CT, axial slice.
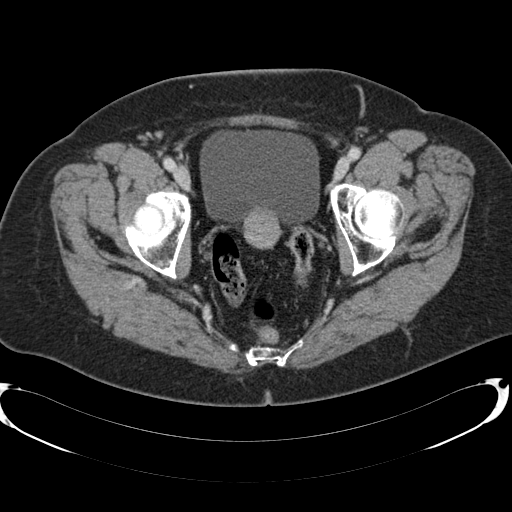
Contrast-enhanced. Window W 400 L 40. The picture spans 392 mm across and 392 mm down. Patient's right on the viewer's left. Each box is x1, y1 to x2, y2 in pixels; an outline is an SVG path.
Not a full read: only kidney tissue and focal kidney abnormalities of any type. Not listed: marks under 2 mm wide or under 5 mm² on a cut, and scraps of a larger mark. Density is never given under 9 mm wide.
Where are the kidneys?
This slice is about 14 cm below the level of the kidneys and shows no kidney.
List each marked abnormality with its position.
None.